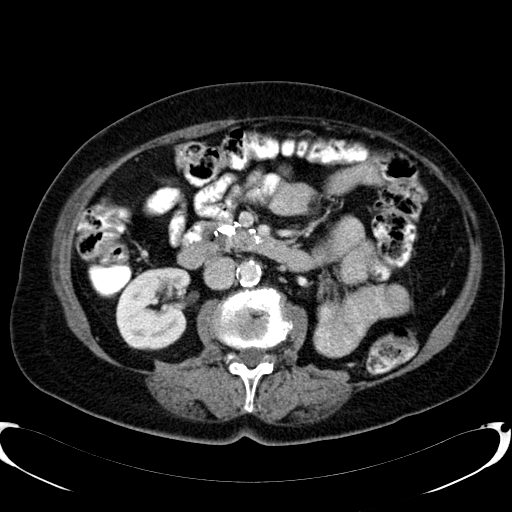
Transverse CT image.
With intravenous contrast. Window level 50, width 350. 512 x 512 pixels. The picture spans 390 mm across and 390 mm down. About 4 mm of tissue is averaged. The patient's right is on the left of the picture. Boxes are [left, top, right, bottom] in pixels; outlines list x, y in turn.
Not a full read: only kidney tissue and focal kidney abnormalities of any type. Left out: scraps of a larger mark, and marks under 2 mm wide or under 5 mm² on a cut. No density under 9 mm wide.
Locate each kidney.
The right renal parenchyma is at [114, 266, 192, 351]. The left kidney is absent.
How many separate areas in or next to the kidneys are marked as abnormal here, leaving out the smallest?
None.
No focal lesion is recorded in the right kidney on this cut.